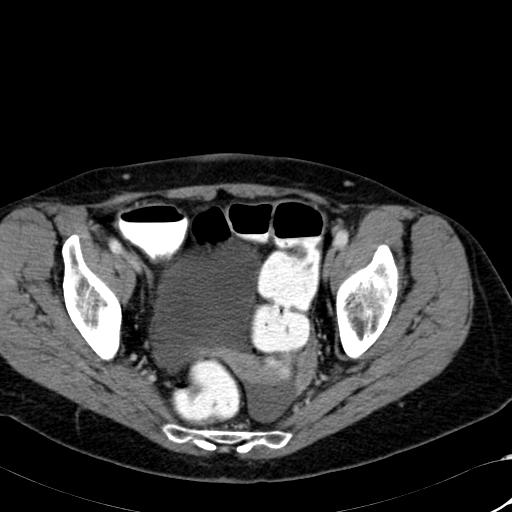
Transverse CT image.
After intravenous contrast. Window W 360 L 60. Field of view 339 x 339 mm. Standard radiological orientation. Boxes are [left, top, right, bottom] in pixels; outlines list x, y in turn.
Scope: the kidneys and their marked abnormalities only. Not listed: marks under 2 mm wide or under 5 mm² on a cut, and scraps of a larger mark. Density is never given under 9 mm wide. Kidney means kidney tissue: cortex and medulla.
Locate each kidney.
This slice is about 13 cm below the level of the kidney and shows no kidney.
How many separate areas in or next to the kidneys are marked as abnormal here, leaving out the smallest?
None.